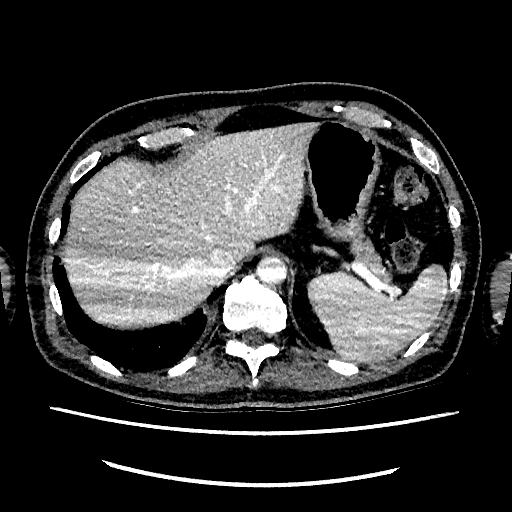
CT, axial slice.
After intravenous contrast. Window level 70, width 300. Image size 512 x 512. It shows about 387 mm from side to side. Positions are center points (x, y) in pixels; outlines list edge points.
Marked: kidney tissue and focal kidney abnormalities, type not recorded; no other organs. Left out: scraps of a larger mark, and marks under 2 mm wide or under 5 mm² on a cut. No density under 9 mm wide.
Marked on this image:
The slice lies above the level of the kidney, by less than 3 cm; no kidney tissue is cut.